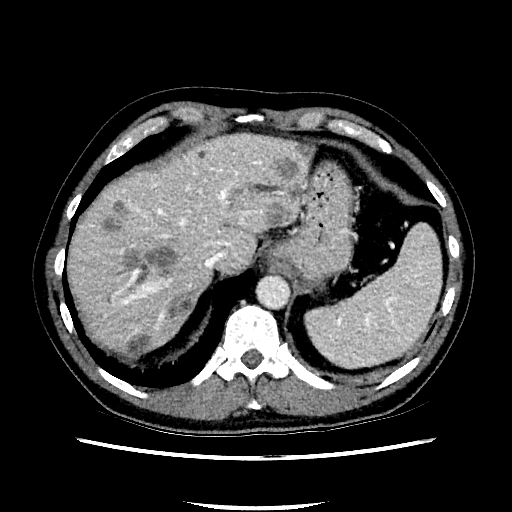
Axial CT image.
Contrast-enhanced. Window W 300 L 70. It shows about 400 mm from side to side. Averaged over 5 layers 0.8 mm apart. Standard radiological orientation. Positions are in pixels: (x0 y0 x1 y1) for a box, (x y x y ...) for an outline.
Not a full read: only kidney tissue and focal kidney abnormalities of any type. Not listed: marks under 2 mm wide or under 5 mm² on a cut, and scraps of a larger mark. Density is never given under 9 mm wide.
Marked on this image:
No kidney is on this slice, which lies roughly 3 cm above the level of the kidneys.